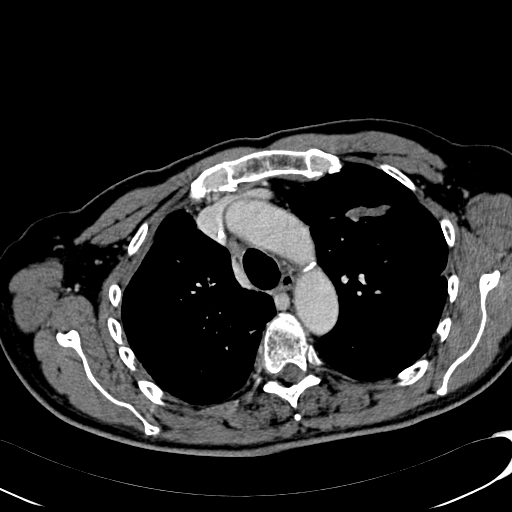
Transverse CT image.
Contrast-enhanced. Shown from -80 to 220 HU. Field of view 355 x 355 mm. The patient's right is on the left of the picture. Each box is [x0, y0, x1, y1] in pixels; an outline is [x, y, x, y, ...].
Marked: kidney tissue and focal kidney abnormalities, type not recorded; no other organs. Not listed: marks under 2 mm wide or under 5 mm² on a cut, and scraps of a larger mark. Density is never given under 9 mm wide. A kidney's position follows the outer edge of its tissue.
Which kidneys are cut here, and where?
This slice is about 18 cm above the level of the kidneys and shows no kidney.
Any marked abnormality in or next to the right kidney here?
No.
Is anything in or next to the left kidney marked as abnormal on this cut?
No.